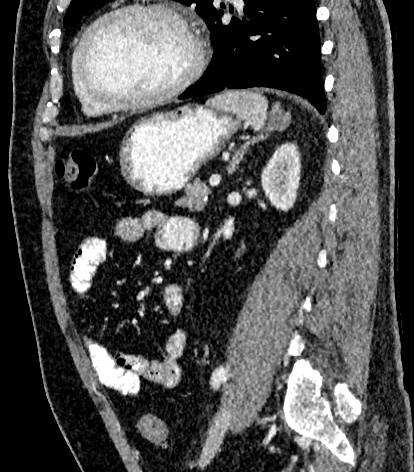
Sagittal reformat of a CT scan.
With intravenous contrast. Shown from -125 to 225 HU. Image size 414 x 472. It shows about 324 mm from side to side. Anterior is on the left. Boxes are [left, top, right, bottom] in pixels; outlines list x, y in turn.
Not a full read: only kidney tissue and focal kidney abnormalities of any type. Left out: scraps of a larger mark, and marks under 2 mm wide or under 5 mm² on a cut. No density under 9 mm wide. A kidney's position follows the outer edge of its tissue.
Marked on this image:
Left kidney tissue: [261, 142, 302, 212].
No focal abnormality is recorded in the left kidney on this cut.